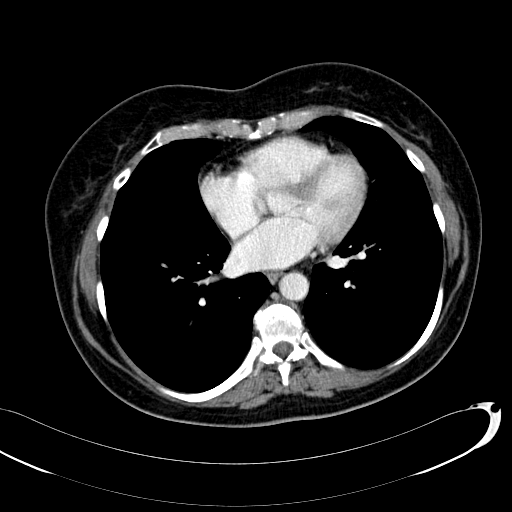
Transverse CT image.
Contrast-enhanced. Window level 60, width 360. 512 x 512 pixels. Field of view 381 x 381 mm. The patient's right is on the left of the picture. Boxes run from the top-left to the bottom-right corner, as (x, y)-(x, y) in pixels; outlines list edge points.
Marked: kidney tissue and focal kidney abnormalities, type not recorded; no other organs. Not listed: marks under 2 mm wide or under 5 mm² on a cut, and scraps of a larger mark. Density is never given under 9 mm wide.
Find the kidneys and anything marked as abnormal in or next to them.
The slice lies above the level of the kidneys, by roughly 11 cm; no kidney tissue is cut.